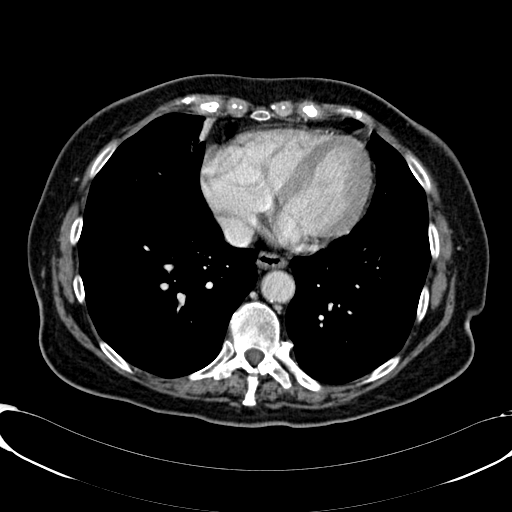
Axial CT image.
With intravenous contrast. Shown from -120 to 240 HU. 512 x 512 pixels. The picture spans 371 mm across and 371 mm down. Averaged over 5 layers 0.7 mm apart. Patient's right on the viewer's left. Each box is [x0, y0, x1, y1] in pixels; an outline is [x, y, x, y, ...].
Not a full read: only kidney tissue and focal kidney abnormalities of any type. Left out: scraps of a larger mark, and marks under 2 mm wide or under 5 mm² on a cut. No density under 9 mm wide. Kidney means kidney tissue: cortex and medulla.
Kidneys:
No kidney is on this slice, which lies roughly 6 cm above the level of the kidneys.